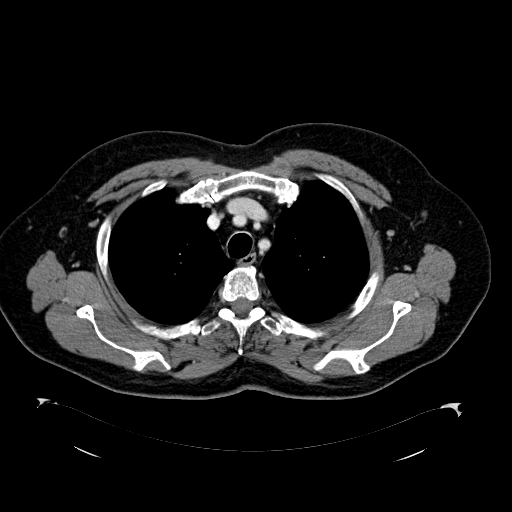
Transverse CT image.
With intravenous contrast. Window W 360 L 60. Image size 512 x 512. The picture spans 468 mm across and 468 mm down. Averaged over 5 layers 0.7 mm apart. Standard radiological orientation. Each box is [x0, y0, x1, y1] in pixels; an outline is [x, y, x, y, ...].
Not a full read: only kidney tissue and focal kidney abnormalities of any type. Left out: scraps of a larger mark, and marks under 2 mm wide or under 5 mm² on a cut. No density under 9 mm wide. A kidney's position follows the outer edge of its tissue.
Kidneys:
The slice lies above the level of the kidneys, by about 21 cm; no kidney tissue is cut.